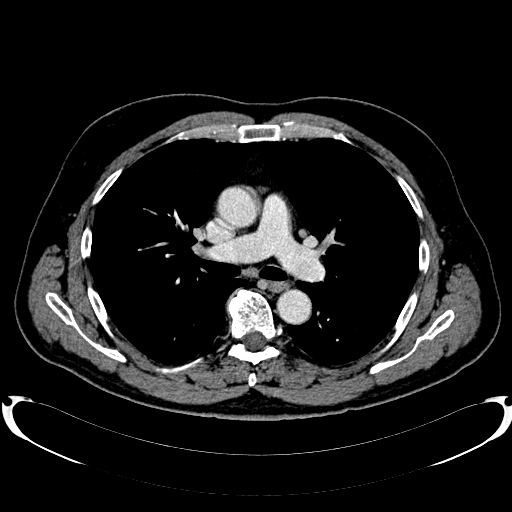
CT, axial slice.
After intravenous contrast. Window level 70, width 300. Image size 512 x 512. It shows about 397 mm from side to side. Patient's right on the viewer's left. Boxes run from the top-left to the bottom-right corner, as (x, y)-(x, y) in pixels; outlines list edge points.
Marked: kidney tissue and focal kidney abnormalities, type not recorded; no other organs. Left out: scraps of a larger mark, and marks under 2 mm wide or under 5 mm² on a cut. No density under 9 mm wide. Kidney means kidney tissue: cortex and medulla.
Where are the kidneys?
This slice is about 17 cm above the level of the kidneys and shows no kidney.
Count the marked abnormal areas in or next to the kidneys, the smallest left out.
None.